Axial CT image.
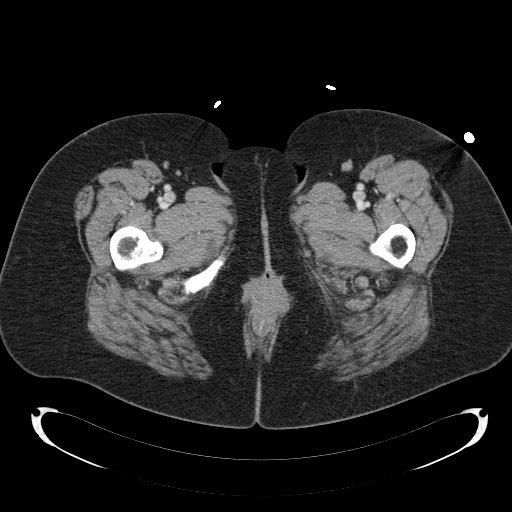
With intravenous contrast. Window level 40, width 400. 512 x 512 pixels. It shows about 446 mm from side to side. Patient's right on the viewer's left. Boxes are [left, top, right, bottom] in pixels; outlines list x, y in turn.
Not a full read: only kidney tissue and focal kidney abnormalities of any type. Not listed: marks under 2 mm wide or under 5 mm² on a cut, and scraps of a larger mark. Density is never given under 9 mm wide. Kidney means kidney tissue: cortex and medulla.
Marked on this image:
No kidney is on this slice, which lies about 22 cm below the level of the kidneys.